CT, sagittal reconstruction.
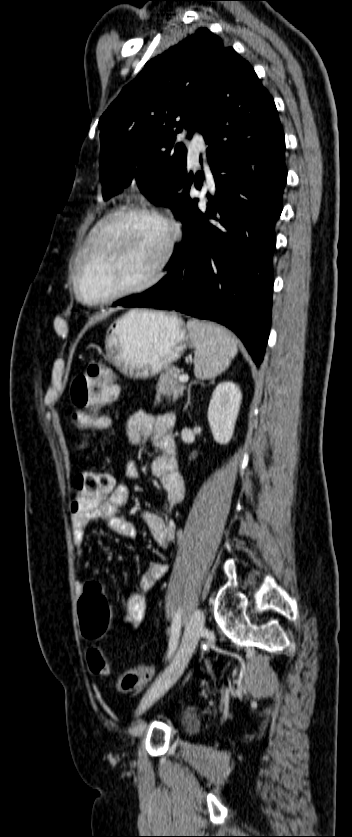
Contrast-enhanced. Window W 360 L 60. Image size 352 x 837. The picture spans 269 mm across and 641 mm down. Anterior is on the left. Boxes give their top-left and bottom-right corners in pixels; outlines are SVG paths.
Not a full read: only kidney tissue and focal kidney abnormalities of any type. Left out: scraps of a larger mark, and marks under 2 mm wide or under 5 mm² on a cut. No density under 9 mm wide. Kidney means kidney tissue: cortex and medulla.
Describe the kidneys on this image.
Left kidney x1=206 y1=380 x2=243 y2=445.
The left kidney shows no marked focal lesion here.